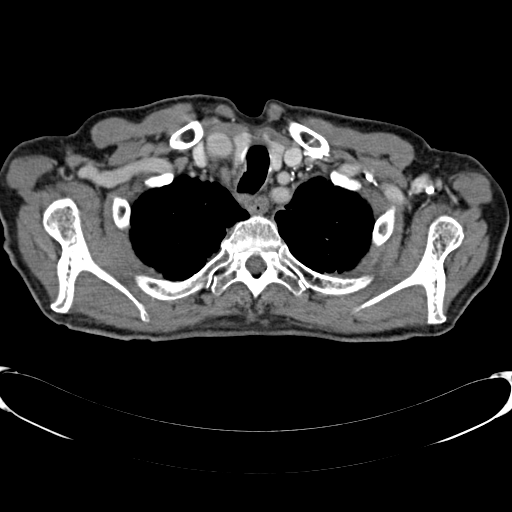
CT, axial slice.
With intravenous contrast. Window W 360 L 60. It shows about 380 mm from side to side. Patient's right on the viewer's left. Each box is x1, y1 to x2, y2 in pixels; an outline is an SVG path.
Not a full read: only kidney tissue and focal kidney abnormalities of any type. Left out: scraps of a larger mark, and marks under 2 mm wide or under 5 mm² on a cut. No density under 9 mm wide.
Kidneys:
No kidney is on this slice, which lies about 25 cm above the level of the kidneys.